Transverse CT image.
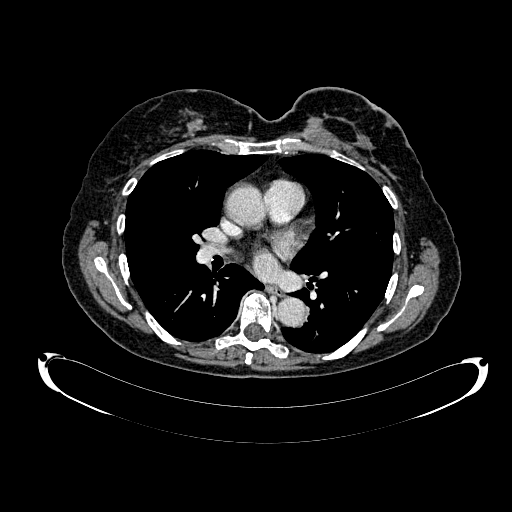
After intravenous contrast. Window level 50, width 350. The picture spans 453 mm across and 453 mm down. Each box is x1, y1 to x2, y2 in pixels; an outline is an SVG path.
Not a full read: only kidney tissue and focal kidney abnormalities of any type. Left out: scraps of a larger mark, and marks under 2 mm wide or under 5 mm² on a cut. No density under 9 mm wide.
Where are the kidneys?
No kidney is on this slice, which lies roughly 14 cm above the level of the kidneys.
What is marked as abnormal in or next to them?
None.